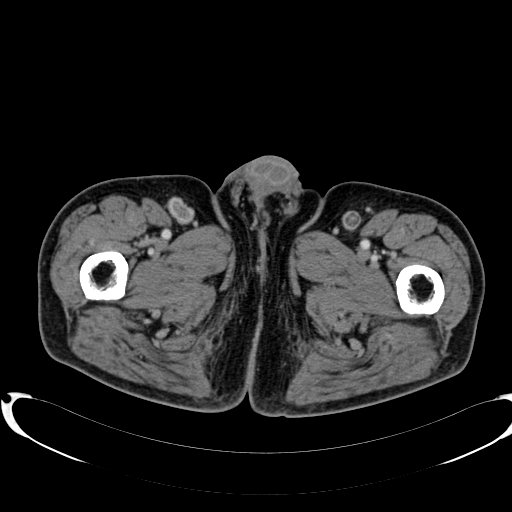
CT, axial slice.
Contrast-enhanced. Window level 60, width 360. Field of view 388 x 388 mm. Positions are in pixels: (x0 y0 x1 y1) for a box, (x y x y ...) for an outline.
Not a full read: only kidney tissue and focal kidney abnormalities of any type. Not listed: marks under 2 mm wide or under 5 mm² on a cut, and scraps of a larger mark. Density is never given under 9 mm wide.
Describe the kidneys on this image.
The slice lies below the level of the kidneys, by about 24 cm; no kidney tissue is cut.